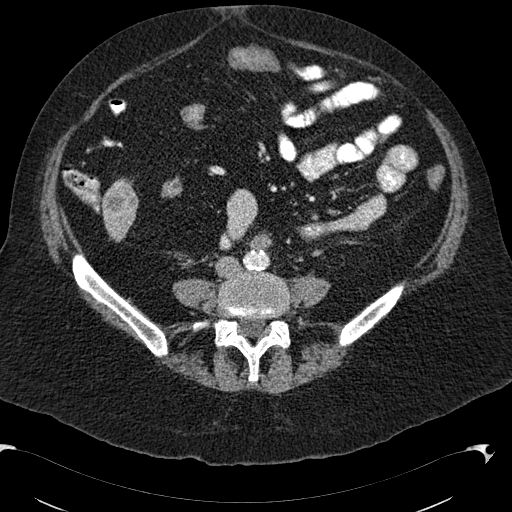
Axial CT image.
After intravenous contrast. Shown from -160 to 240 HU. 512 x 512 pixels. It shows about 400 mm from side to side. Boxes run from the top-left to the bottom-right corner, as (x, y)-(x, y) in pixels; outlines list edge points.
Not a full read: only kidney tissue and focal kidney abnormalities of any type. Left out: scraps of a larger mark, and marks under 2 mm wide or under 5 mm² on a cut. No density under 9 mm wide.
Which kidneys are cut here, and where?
The slice lies below the level of the kidneys, by less than 3 cm; no kidney tissue is cut.
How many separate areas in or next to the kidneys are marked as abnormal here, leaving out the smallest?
None.